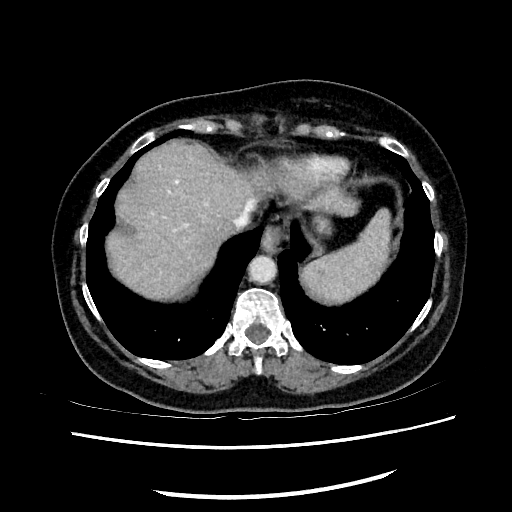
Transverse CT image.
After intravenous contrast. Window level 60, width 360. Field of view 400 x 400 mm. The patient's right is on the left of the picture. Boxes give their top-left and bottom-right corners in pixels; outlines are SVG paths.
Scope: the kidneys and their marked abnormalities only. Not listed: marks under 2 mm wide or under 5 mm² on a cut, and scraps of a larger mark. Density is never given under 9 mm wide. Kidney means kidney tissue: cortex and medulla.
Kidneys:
No kidney is on this slice, which lies roughly 3 cm above the level of the kidneys.